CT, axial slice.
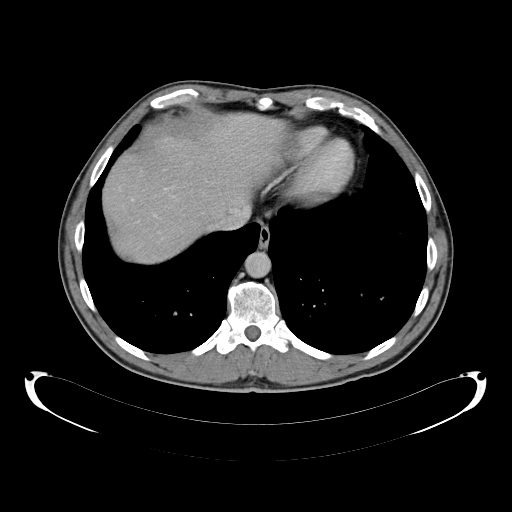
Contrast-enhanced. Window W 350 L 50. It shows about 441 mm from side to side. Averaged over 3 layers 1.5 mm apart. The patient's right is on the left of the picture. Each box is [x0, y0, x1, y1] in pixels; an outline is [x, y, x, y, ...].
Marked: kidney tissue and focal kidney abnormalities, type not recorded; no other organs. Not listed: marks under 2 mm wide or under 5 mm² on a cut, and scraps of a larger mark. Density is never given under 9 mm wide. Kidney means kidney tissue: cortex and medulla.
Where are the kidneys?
No kidney is on this slice, which lies roughly 6 cm above the level of the kidneys.
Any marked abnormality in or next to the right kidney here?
No.
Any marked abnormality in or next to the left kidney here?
No.